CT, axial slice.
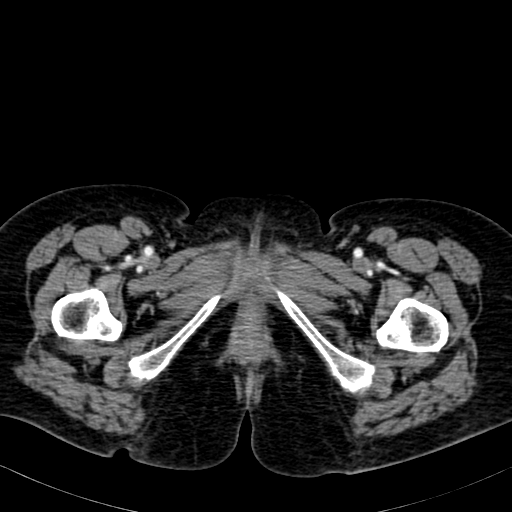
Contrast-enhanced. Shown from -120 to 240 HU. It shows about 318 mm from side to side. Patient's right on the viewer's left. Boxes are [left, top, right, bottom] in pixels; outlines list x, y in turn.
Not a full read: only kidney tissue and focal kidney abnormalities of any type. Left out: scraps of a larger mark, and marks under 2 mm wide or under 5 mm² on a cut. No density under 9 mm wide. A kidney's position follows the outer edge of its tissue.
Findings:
This slice is roughly 24 cm below the level of the kidneys and shows no kidney.